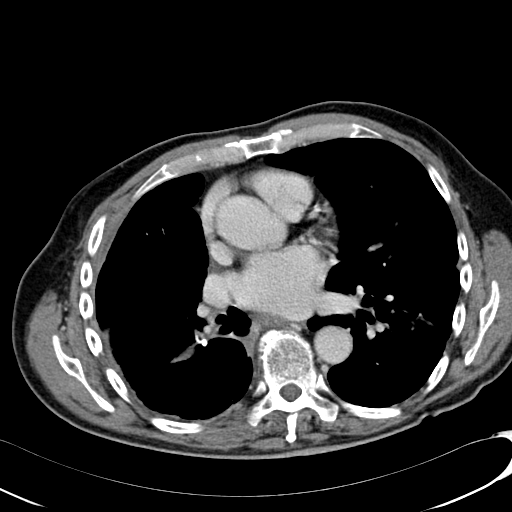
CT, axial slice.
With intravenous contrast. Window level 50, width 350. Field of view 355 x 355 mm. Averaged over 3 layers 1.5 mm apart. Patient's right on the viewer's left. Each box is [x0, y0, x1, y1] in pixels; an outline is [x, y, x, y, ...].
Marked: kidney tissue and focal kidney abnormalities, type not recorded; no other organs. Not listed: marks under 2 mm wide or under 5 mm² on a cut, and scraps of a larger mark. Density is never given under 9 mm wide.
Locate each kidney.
This slice is roughly 11 cm above the level of the kidneys and shows no kidney.
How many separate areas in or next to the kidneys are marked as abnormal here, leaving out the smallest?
None.